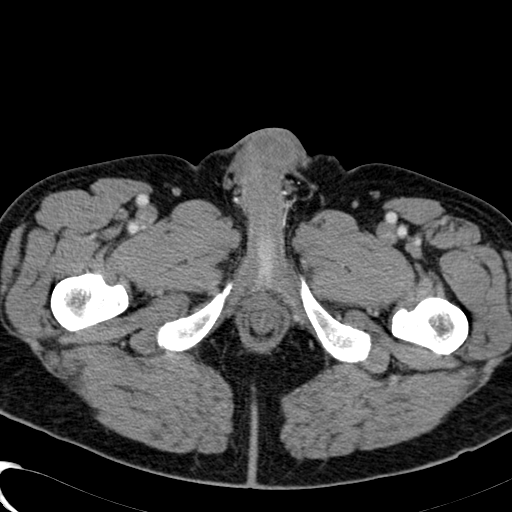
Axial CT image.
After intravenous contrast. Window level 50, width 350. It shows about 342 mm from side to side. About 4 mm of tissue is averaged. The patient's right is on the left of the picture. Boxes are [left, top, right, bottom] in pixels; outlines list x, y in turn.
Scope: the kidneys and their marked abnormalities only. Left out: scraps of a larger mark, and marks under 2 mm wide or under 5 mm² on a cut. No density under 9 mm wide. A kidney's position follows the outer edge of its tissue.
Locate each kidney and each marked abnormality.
This slice is about 21 cm below the level of the kidneys and shows no kidney.